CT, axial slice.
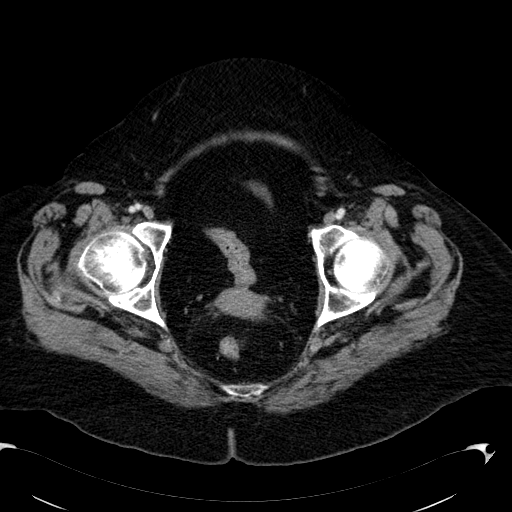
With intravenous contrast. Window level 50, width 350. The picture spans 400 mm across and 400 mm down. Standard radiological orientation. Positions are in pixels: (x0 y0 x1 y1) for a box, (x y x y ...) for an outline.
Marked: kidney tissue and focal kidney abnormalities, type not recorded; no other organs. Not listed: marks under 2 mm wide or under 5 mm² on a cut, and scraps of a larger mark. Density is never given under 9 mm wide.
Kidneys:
The slice lies below the level of the kidneys, by roughly 17 cm; no kidney tissue is cut.